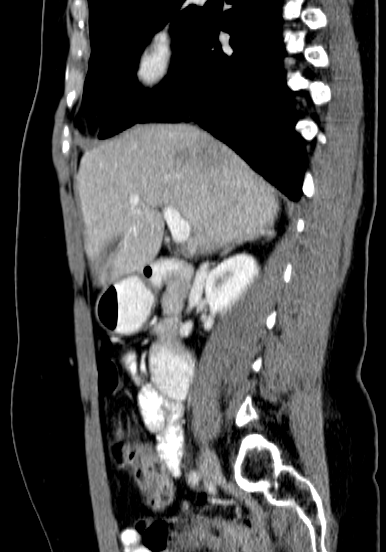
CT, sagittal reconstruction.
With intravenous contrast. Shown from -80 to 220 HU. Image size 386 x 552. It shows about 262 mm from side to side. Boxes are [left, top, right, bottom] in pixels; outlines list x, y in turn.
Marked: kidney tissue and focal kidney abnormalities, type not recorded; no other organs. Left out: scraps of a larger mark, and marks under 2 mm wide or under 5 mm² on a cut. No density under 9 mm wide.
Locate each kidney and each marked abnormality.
Right kidney [203, 252, 260, 315].
No focal abnormality is marked in the right kidney on this image.